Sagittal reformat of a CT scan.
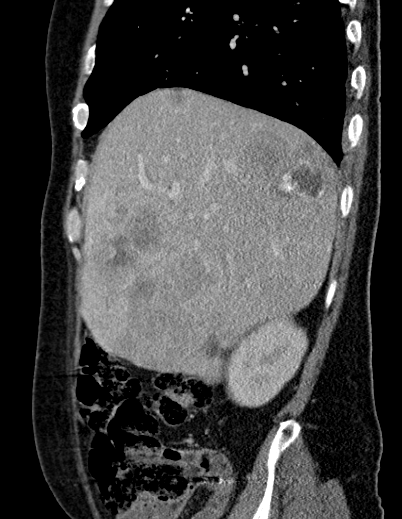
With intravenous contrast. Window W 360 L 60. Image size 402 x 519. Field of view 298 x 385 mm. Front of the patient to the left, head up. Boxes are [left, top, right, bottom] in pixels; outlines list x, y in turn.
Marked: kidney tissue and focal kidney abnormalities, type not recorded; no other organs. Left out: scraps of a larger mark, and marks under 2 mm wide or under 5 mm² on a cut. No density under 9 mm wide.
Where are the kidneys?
The right renal parenchyma is at [225, 320, 309, 407].
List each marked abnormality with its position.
No lesion is recorded in the right kidney on this cut.